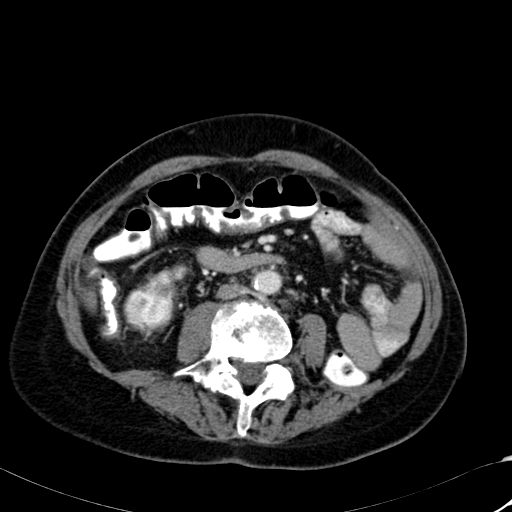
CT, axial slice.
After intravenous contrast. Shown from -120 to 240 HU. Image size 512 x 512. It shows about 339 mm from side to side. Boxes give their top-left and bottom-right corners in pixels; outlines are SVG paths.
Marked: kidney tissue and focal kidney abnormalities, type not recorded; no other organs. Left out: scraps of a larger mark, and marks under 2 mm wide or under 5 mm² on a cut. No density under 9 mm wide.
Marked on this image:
The right renal parenchyma is at x1=123 y1=264 x2=187 y2=332, at the level of its lower pole. The left kidney is not seen on this cut.
No focal lesion is recorded in the right kidney on this cut.